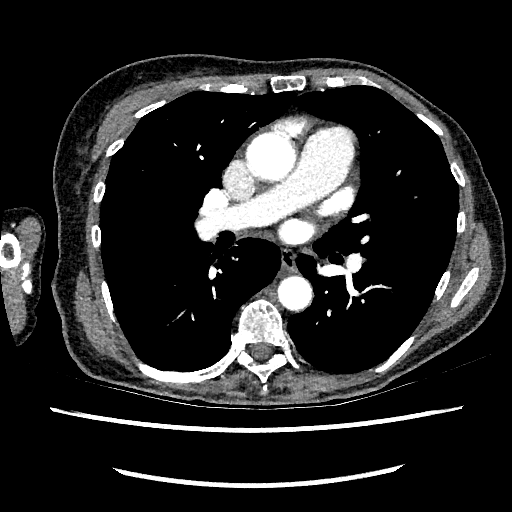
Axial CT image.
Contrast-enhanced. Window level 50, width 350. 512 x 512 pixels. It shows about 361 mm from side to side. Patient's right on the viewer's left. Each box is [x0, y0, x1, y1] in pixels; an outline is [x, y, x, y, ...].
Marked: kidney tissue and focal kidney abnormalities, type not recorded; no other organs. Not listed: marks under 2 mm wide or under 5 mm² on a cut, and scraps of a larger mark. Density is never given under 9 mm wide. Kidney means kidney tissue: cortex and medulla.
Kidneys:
The slice lies above the level of the kidneys, by roughly 9 cm; no kidney tissue is cut.